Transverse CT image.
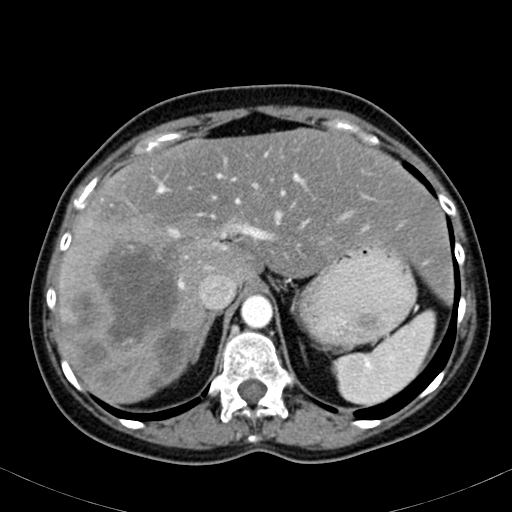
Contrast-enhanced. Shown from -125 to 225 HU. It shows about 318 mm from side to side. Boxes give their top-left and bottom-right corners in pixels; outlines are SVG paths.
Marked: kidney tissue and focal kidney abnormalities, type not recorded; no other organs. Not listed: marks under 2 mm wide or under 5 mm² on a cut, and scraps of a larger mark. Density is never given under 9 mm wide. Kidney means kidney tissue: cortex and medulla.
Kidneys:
This slice is less than 3 cm above the level of the kidneys and shows no kidney.